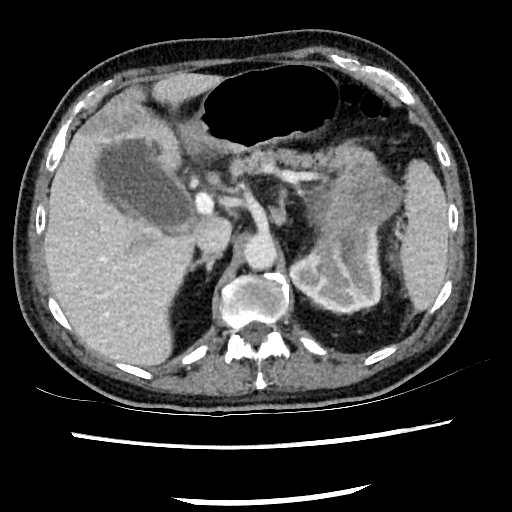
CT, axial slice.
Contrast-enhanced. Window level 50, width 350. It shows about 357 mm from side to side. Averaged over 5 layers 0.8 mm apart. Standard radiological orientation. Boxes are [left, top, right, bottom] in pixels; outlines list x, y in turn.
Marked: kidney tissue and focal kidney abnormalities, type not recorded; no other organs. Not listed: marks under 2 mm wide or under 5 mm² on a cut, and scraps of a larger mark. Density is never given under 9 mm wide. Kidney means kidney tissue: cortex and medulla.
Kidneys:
The right kidney is not seen on this cut. Left kidney tissue: outline [378, 225, 378, 255, 381, 271, 381, 298, 379, 304, 375, 305, 374, 307, 356, 311, 352, 314, 337, 314, 329, 310, 326, 310, 323, 307, 314, 303, 309, 297, 295, 286, 291, 278, 291, 270, 293, 266, 307, 255, 315, 245, 317, 239, 317, 231, 319, 234, 321, 230, 326, 234, 331, 236, 350, 236, 359, 235, 362, 232].
[{"finding": "focal abnormality", "kidney": "left", "site": "anterior part", "size": "66 x 48 mm", "density": "about 65 HU inside, close to the kidney tissue beside it (about 65 HU)", "location": "outline [353, 166, 368, 166, 376, 168, 398, 186, 402, 194, 401, 203, 394, 215, 390, 219, 377, 226, 372, 227, 360, 235, 327, 235, 311, 219, 309, 213, 310, 201, 314, 195]"}]